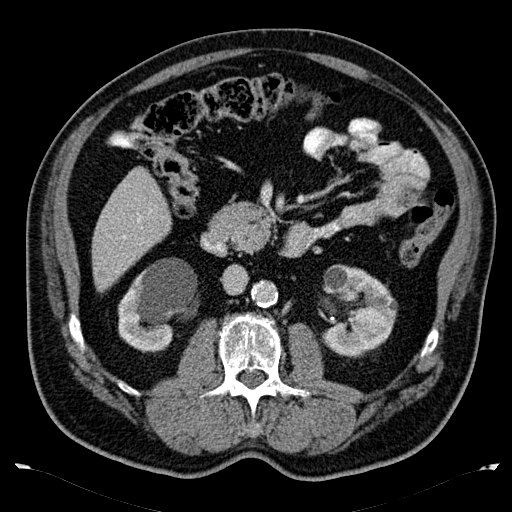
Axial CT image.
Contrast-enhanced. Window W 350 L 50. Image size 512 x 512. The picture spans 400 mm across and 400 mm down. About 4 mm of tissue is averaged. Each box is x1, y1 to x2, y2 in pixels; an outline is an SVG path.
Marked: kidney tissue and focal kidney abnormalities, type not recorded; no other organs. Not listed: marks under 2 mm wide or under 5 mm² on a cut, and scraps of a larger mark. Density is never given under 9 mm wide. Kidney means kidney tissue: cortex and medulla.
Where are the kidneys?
Right kidney tissue: outline M142 273L143 275L141 283V291L139 295V301L136 306V312L142 321L138 323L144 329L147 330H153L156 327H169L171 330L172 337L168 345L166 348L159 352H144L127 342L118 333L119 303L123 300L125 294L131 287L136 290L139 287L134 284V280Z. Left kidney tissue: outline M343 266L362 271L376 279L387 289L393 301L388 306V307L393 310H397V317L395 318L396 322L388 339L380 346L373 349L367 351H363L362 349L360 355L340 354L331 349L323 338L326 331L335 327V325L338 324H344L348 331H352L355 327L356 318L361 314L367 303L365 296L361 293H352L350 291H338L344 285L347 279V274Z, at the level of its interpolar region.
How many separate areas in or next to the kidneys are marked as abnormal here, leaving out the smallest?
Six.
Abnormality of the right kidney, anterior part, 6 x 4 mm, at x1=130 y1=283 x2=140 y2=291.
57 x 43 mm abnormality of the right kidney, anteromedial part, outline M168 258L183 259L191 266L193 271L198 276L197 292L190 304L185 309L181 311L170 312L167 315V319L163 324L150 325L138 317L136 313V305L139 300V294L141 290L142 276L147 268L152 265L155 261Z; mean about 10 HU, near water density, hypodense to the adjacent parenchyma (100 HU).
20 x 17 mm abnormality of the left kidney, anteromedial part, at x1=324 y1=266 x2=348 y2=291; about 5 HU inside, near water density.
Left renal abnormality, at x1=359 y1=348 x2=365 y2=355; under 5 mm on this cut.
Left renal abnormality, at x1=374 y1=294 x2=388 y2=307; seen only at its margin on this cut.
The left kidney has an abnormality of 8 x 7 mm, at x1=387 y1=300 x2=400 y2=311.